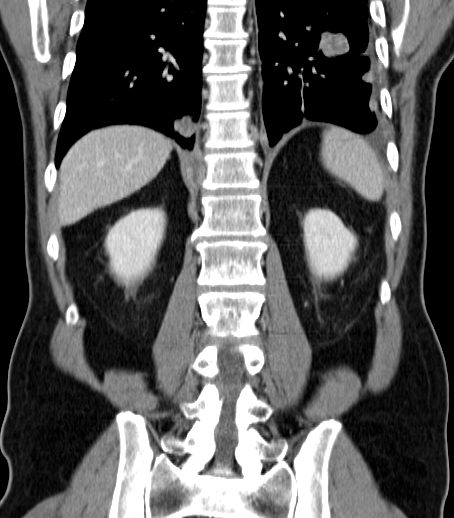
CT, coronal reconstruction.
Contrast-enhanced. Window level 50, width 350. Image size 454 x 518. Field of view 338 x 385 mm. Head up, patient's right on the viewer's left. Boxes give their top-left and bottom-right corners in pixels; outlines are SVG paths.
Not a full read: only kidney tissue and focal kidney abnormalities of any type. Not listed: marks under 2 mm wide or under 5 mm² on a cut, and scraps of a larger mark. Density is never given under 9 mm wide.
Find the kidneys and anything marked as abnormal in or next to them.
The right renal parenchyma is at x1=103 y1=209 x2=166 y2=286. Left kidney tissue: x1=302 y1=207 x2=358 y2=281.
No focal abnormality is recorded in either kidney on this cut.